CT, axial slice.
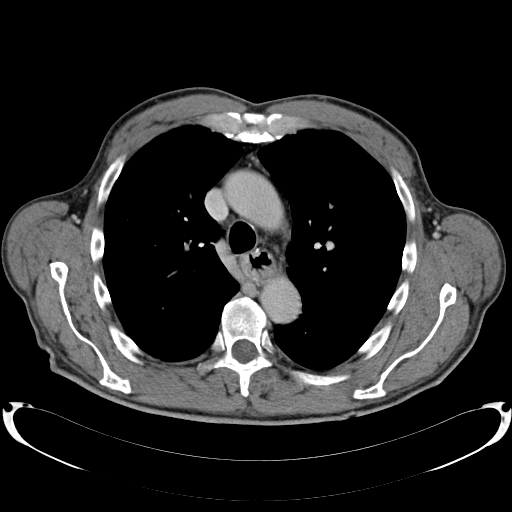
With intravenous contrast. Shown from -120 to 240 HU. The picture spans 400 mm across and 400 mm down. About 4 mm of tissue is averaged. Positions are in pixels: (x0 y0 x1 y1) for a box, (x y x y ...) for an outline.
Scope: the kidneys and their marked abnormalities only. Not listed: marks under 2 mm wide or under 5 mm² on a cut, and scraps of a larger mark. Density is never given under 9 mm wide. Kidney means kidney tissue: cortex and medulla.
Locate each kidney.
The slice lies above the level of the kidneys, by roughly 13 cm; no kidney tissue is cut.
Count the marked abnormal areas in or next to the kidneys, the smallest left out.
None.